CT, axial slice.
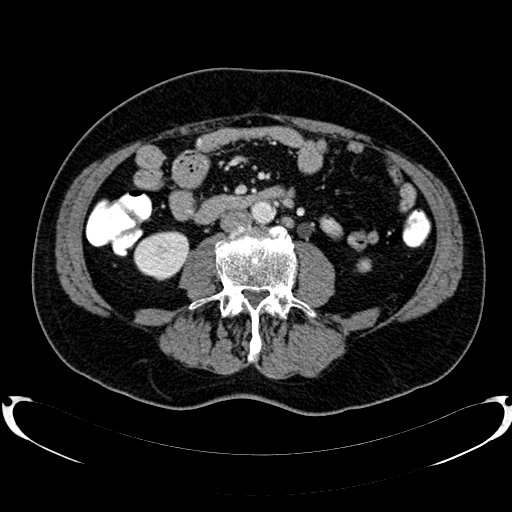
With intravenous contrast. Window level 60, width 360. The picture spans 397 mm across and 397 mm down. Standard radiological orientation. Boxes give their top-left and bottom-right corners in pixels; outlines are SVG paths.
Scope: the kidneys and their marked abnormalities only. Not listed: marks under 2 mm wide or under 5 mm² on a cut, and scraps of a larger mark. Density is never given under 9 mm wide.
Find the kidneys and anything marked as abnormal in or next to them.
Right kidney tissue: x1=132 y1=231 x2=190 y2=279, cut through its lower pole. Left kidney tissue: x1=354 y1=255 x2=373 y2=275, cut through its lower pole.
No abnormality is recorded in either kidney on this cut.